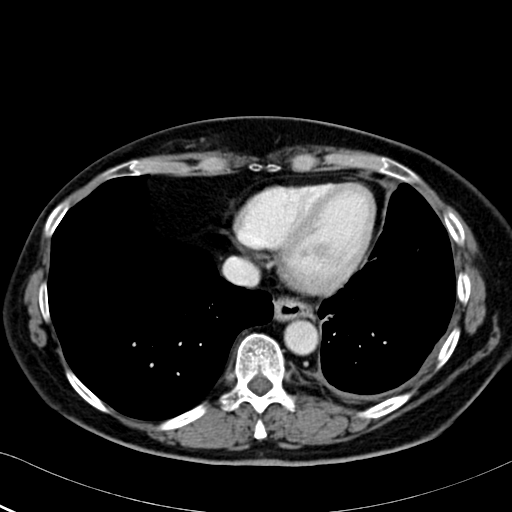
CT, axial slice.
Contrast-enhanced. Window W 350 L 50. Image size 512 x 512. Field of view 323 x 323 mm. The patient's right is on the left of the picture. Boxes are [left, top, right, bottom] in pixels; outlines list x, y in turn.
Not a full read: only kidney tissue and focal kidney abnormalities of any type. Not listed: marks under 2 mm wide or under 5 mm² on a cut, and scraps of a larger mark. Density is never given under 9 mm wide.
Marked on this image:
No kidney is on this slice, which lies about 7 cm above the level of the kidneys.